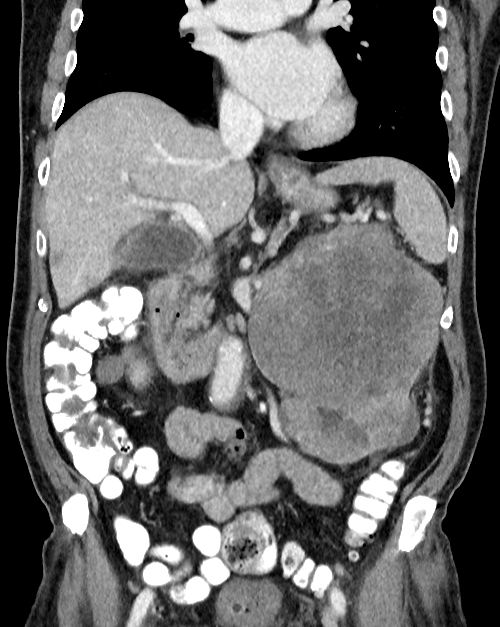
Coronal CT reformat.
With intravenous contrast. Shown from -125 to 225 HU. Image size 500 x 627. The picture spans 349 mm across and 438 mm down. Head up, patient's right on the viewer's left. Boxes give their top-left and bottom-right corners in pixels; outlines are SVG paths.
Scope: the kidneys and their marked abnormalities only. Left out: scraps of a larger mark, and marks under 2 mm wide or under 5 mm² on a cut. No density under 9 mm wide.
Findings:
The right renal parenchyma is at x1=132 y1=363 x2=145 y2=385. On the left, this cut meets only the focal lesion; it joins the kidney tissue on other slices.
23 mm focal lesion of the right kidney, at x1=96 y1=354 x2=127 y2=385; mean about 45 HU, darker than the nearby kidney tissue (about 105 HU). The left kidney has a focal lesion of 171 mm, outline M341 223L383 224L384 228L394 235V246L406 256L426 267L433 277L440 282L442 290V309L440 312V321L438 327V343L430 364L424 368L425 370L417 383L410 391L415 397L414 403L418 418V431L415 438L408 444L384 448L359 458L353 464L347 465L332 464L318 456L311 455L304 451L291 435L284 432L285 429L279 420V408L282 404V398L278 395L279 389L275 385H273L266 376H264L263 372L256 364L248 332V323L254 298L256 294L261 291V274L266 271L272 270L280 263L291 257L298 245L311 235L324 234L331 231L338 224Z; about 50 HU inside.
Summary: two marked focal lesions; the largest, on the left, measures 171 mm.